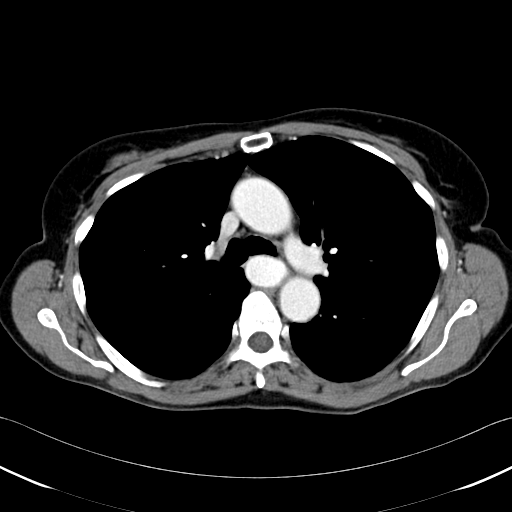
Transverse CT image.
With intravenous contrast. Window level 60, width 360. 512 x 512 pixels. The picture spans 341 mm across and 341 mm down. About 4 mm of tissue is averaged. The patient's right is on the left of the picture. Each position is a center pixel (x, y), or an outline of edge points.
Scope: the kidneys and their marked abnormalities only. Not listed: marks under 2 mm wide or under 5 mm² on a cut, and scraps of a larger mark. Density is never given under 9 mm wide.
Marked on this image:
No kidney is on this slice, which lies roughly 14 cm above the level of the kidneys.